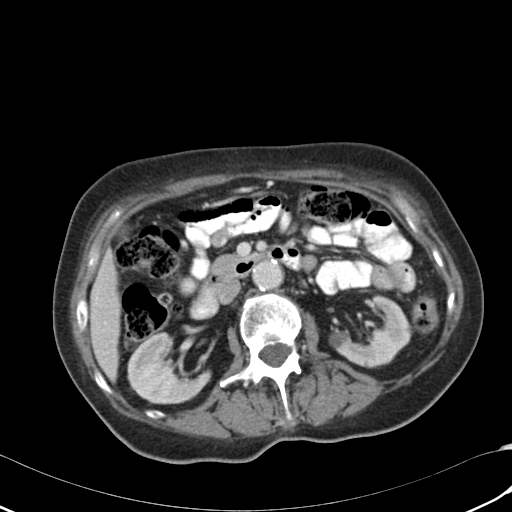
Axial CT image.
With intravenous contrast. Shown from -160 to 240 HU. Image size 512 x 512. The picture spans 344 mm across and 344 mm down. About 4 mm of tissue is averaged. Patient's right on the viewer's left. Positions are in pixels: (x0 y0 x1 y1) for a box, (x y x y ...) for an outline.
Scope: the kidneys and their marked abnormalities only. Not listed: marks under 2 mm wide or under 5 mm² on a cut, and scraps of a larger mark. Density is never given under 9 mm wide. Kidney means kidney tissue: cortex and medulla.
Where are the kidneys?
Right kidney tissue: (126 330 213 407), at the level of its mid portion. Left kidney tissue: outline (376 297 383 297 394 302 402 310 407 318 409 327 408 329 411 335 408 344 390 363 378 367 367 367 366 363 363 366 349 361 336 350 348 338 354 342 366 344 375 337 375 333 378 330 383 328 383 314 374 303 374 298); the slice crosses its mid portion.
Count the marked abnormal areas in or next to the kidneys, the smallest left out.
Three.
Abnormality of the left kidney, medial part, 14 x 10 mm, at (328 331 349 350); average density 15 HU, lower than the kidney tissue beside it (about 105 HU).
Abnormality of the left kidney, at (363 362 368 368); under 5 mm on this cut.
Abnormality of the left kidney, lateral part, 5 x 5 mm, at (407 325 416 334).
The right kidney shows no marked abnormality here.